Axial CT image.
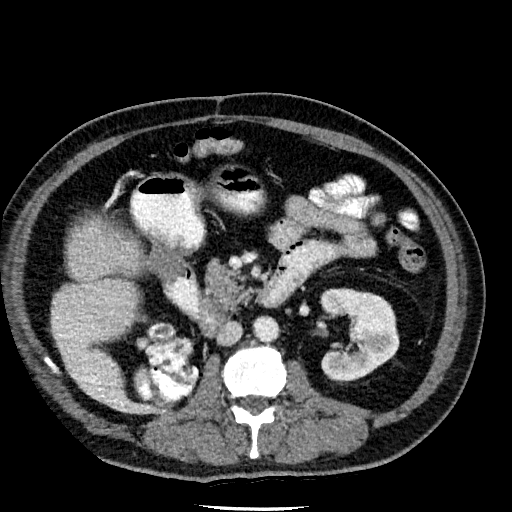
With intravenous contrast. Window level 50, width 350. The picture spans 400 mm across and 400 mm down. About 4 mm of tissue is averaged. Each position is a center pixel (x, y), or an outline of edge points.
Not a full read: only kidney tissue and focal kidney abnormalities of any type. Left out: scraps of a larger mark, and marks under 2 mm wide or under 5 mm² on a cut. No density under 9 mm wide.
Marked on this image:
The right kidney is absent. Left kidney tissue: outline (331, 289) (357, 290) (357, 292) (362, 292) (366, 295) (372, 295) (383, 300) (388, 305) (393, 314) (395, 328) (397, 336) (399, 338) (399, 346) (397, 347) (394, 355) (390, 359) (369, 373) (351, 380) (332, 379) (326, 374) (322, 366) (324, 357) (328, 354) (352, 354) (356, 353) (359, 350) (359, 347) (354, 338) (355, 325) (353, 319) (346, 313) (328, 312) (324, 305) (324, 297) (327, 293) (331, 291), at the level of its interpolar region.
The left kidney shows no marked abnormality here.